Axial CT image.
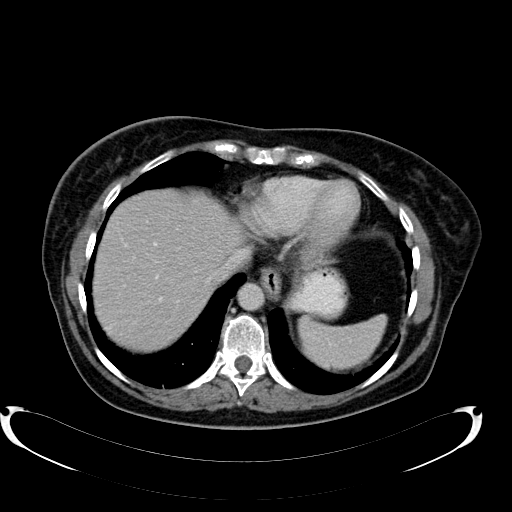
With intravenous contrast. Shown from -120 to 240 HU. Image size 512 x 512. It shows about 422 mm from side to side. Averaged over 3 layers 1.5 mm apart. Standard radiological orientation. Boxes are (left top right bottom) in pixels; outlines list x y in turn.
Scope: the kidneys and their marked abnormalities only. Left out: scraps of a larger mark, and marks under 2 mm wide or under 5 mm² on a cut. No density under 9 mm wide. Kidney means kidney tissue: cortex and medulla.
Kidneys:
No kidney is on this slice, which lies about 5 cm above the level of the kidneys.